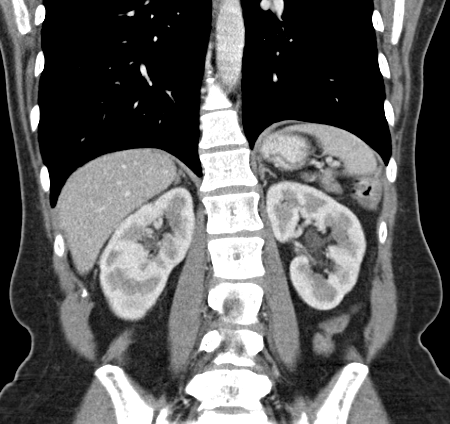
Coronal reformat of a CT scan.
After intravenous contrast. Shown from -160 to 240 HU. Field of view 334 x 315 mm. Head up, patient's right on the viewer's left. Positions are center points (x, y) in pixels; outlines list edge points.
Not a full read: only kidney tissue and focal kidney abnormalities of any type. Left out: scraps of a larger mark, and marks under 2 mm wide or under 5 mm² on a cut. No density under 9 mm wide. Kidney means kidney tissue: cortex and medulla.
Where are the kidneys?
Right kidney tissue: outline (181, 188) (186, 190) (191, 196) (191, 202) (194, 213) (193, 236) (187, 252) (183, 259) (171, 270) (163, 290) (157, 300) (144, 313) (143, 316) (140, 319) (121, 317) (114, 312) (101, 286) (100, 262) (108, 243) (124, 219) (151, 202) (155, 201) (161, 195) (171, 190). Left kidney tissue: outline (279, 183) (294, 183) (311, 187) (349, 209) (357, 217) (359, 221) (365, 239) (365, 249) (362, 260) (359, 265) (358, 276) (354, 285) (346, 293) (336, 307) (330, 309) (316, 309) (307, 303) (298, 293) (294, 285) (290, 274) (290, 267) (296, 258) (304, 257) (307, 259) (307, 264) (314, 273) (319, 273) (326, 277) (328, 276) (336, 267) (336, 265) (327, 254) (328, 248) (344, 233) (332, 229) (314, 220) (307, 218) (300, 218) (297, 222) (293, 236) (288, 241) (281, 242) (273, 231) (267, 207) (267, 197) (269, 190) (272, 186).
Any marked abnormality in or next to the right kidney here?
No. No focal abnormality is marked in the right kidney on this image.
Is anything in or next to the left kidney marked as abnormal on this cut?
No. The left kidney shows no marked lesion here.